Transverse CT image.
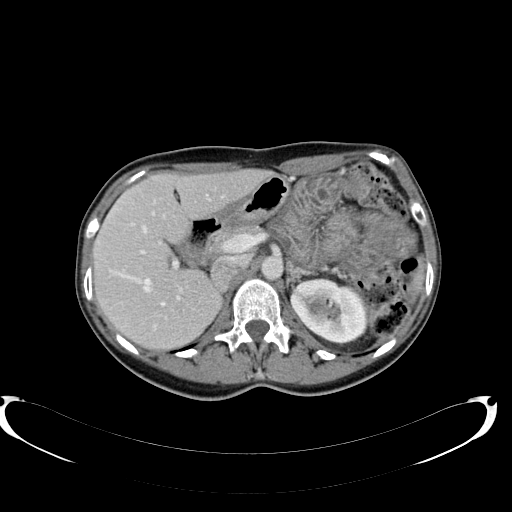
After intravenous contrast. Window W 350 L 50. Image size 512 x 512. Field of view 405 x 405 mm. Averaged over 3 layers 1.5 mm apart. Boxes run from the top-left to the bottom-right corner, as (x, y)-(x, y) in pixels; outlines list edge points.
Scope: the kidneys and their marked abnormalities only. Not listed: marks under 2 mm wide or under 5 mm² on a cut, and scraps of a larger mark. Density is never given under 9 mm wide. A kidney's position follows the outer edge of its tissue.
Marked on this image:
The right renal fossa holds no kidney. Left kidney tissue: outline (312, 279) (331, 280) (340, 288) (352, 289) (361, 298) (363, 302) (365, 317) (367, 320) (367, 328) (361, 335) (358, 335) (350, 341) (338, 343) (330, 341) (329, 339) (315, 333) (302, 321) (294, 307) (291, 305) (291, 294) (298, 285) (307, 281) (311, 281), at the level of its upper pole.
Left renal focal abnormality, at (308, 303)-(318, 314); only its edge is cut here.